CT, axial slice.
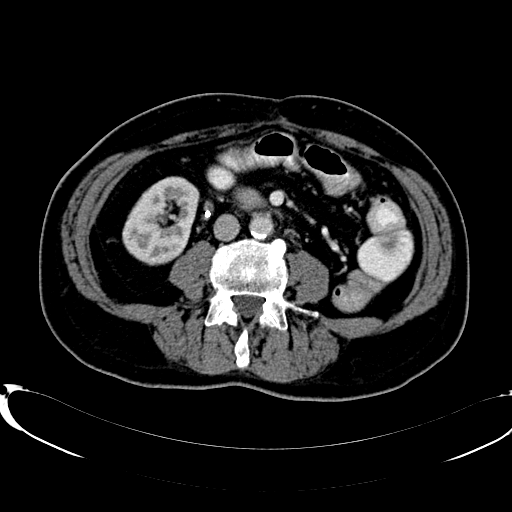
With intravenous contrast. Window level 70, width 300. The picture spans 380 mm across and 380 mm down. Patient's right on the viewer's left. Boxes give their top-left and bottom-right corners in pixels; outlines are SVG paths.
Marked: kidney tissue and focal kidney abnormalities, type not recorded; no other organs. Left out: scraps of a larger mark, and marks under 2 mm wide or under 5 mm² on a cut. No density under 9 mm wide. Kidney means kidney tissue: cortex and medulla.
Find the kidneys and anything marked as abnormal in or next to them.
Right kidney x1=121 y1=175 x2=201 y2=267. There is no left kidney.
No focal abnormality is marked in the right kidney on this image.